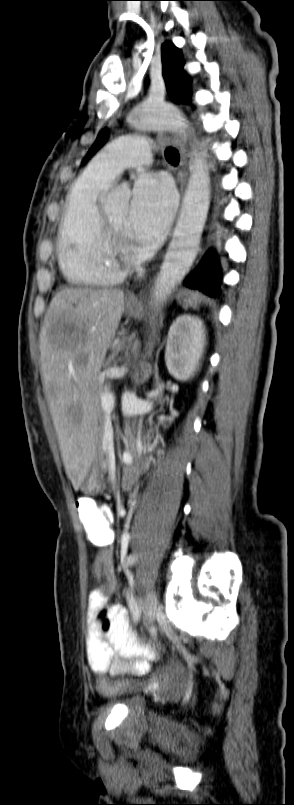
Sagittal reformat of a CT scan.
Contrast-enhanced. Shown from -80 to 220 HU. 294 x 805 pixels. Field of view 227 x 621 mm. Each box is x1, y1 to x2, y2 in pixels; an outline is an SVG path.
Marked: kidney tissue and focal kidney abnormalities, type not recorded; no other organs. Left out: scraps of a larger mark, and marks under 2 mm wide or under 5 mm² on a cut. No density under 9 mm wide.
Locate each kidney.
Left kidney tissue: outline M182 315H190L200 319L205 326L206 336V346L204 349L202 359L198 363V367L193 377L185 381L175 379L171 375L167 366L166 353V344L170 325L178 317Z.
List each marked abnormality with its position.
The left kidney shows no marked lesion here.